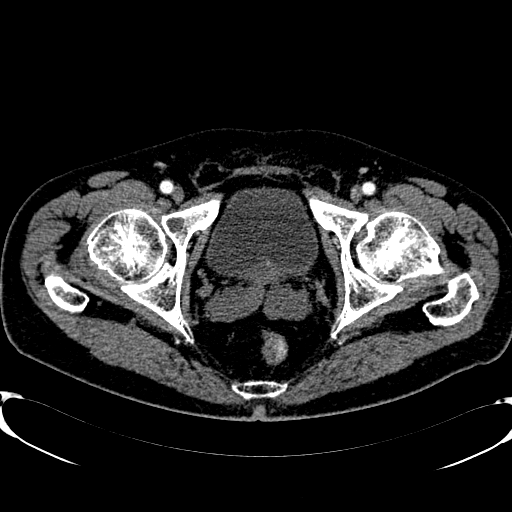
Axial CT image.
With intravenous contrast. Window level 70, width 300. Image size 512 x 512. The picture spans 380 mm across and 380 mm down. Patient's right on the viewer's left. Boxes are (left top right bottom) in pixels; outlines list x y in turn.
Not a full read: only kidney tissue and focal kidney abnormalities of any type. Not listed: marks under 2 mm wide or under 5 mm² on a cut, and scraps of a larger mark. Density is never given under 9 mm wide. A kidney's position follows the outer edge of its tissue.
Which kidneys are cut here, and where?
No kidney is on this slice, which lies roughly 20 cm below the level of the kidneys.
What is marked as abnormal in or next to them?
None.